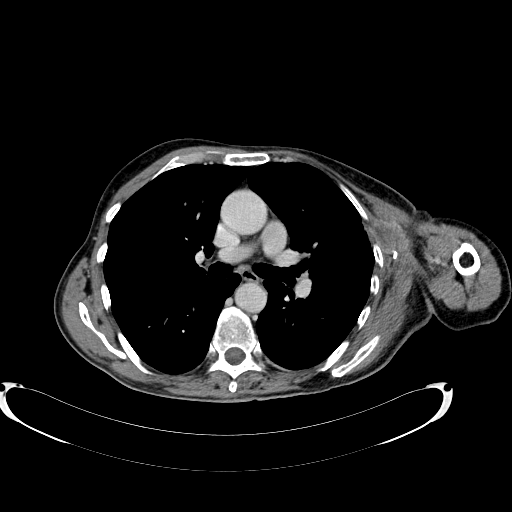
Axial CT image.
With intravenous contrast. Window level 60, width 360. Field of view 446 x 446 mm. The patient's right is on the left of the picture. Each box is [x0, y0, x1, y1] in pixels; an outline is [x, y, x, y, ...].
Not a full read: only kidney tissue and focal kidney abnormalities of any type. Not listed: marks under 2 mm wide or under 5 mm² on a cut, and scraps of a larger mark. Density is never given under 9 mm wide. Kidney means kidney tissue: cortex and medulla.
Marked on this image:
This slice is about 17 cm above the level of the kidneys and shows no kidney.